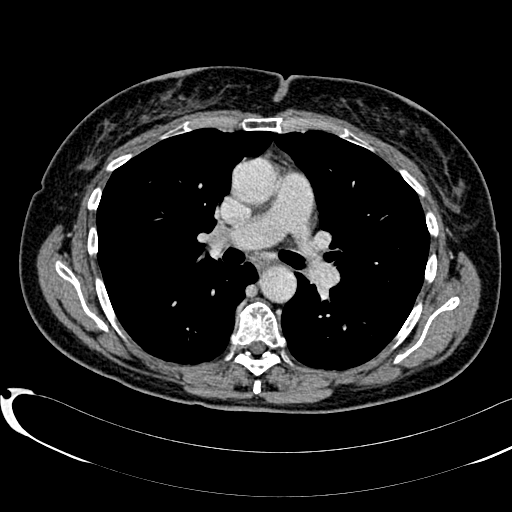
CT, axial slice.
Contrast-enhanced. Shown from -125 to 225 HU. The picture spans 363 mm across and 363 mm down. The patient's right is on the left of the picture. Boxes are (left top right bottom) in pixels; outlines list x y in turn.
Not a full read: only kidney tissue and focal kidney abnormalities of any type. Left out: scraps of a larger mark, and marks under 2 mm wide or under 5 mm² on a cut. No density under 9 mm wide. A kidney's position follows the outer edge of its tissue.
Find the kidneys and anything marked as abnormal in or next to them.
This slice is roughly 15 cm above the level of the kidneys and shows no kidney.